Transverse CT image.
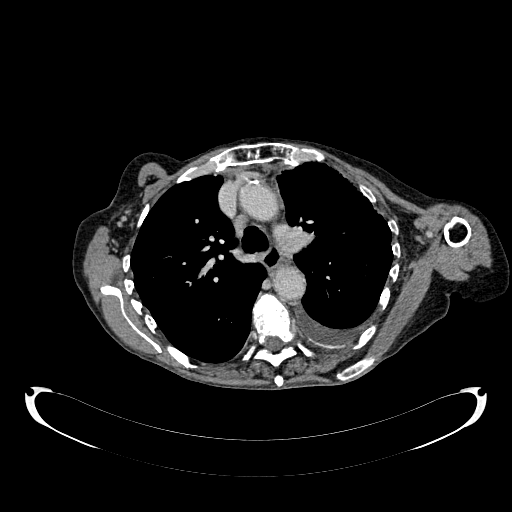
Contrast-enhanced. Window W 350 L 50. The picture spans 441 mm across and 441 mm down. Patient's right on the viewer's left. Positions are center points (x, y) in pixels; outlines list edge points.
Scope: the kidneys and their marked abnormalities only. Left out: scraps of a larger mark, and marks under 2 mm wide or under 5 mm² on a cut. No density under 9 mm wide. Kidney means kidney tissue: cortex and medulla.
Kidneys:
This slice is about 14 cm above the level of the kidneys and shows no kidney.